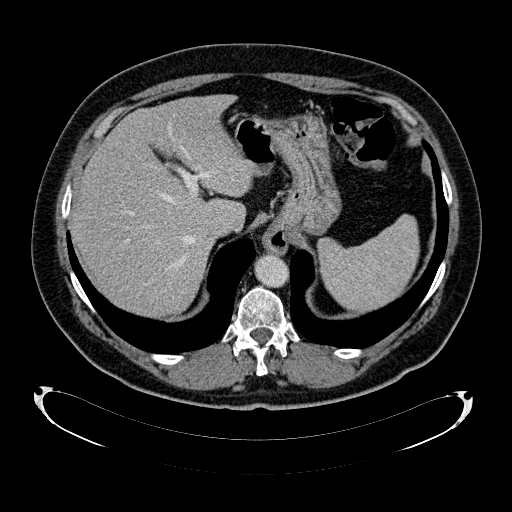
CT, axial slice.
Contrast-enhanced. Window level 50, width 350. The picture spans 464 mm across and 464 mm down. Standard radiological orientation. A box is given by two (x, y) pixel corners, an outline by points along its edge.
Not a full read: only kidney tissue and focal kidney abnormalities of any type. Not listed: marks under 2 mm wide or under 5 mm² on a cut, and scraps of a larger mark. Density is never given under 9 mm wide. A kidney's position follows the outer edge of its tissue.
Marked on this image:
This slice is about 3 cm above the level of the kidneys and shows no kidney.